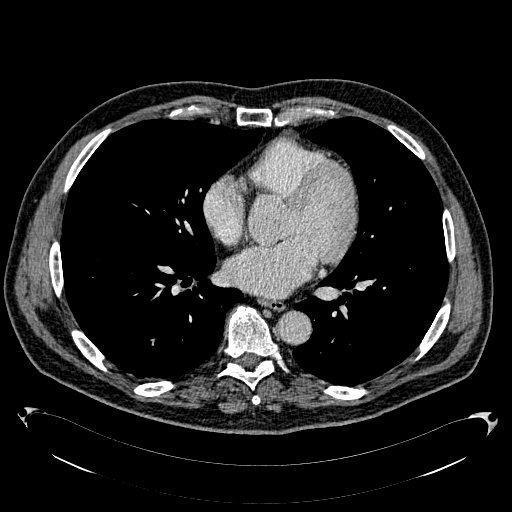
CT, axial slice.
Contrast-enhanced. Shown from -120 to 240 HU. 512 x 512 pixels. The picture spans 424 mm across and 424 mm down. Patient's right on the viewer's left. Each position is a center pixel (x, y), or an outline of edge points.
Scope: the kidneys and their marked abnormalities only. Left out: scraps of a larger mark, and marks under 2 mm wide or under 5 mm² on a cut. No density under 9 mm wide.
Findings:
This slice is roughly 11 cm above the level of the kidney and shows no kidney.